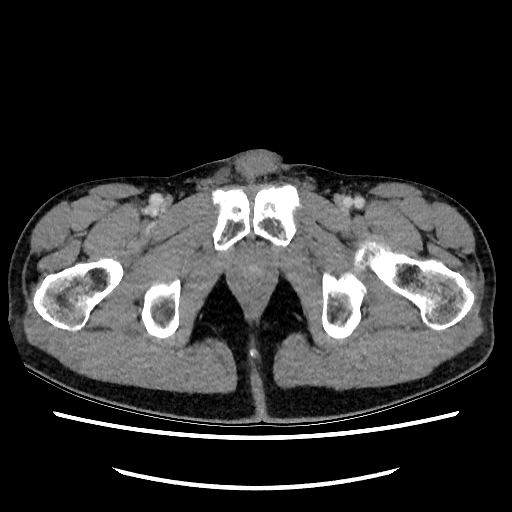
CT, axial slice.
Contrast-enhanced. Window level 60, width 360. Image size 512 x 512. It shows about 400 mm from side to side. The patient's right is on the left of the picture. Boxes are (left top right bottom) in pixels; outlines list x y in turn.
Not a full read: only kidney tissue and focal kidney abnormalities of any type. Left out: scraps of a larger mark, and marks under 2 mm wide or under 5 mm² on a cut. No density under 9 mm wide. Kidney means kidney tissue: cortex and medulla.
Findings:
This slice is roughly 22 cm below the level of the kidneys and shows no kidney.